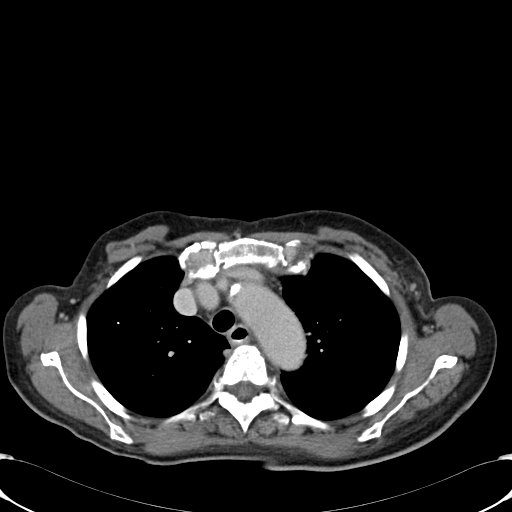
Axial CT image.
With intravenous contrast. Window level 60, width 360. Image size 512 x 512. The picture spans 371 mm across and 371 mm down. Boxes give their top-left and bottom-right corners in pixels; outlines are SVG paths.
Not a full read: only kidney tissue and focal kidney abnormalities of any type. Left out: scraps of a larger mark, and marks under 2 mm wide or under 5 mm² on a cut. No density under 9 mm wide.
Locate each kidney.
No kidney is on this slice, which lies roughly 23 cm above the level of the kidneys.
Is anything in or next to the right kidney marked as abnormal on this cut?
No.
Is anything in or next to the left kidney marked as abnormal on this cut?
No.